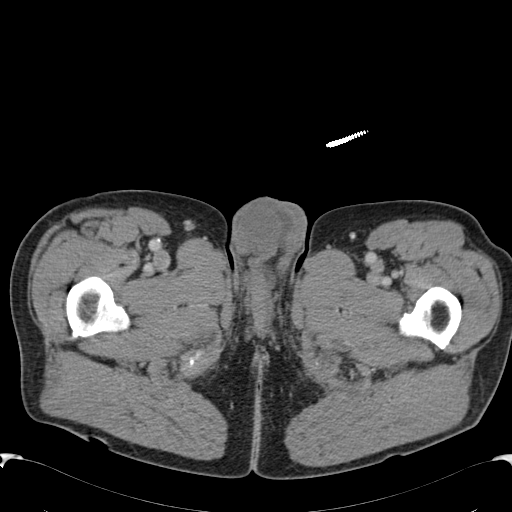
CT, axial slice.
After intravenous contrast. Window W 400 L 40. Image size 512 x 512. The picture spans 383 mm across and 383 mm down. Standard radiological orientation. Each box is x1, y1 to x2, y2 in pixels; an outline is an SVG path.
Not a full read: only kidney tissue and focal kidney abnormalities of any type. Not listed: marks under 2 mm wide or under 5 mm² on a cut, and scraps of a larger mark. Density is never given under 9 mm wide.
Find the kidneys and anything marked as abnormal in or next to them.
No kidney is on this slice, which lies roughly 25 cm below the level of the kidneys.